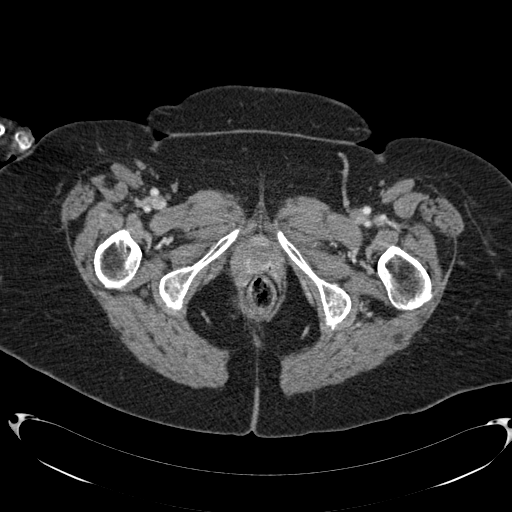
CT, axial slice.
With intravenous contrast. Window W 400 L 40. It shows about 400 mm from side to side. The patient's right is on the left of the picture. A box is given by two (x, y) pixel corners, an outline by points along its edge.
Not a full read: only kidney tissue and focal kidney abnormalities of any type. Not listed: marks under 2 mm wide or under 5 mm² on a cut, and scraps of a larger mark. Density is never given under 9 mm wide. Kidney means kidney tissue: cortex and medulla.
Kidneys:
No kidney is on this slice, which lies roughly 17 cm below the level of the kidneys.